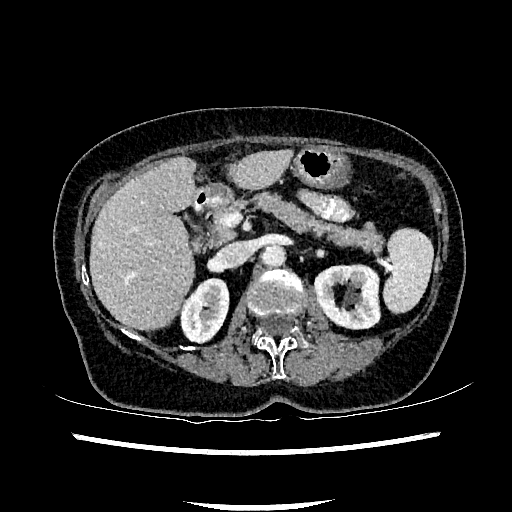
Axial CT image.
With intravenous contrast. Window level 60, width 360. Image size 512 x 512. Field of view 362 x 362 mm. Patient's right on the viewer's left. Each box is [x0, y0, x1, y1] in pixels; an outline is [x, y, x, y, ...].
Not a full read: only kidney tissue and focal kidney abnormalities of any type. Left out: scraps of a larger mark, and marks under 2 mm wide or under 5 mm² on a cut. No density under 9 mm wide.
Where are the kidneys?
Right kidney [179, 276, 231, 344], cut through its upper pole. Left kidney tissue: [312, 264, 383, 332]; the slice crosses its upper pole.
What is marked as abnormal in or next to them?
No abnormality is recorded in either kidney on this cut.